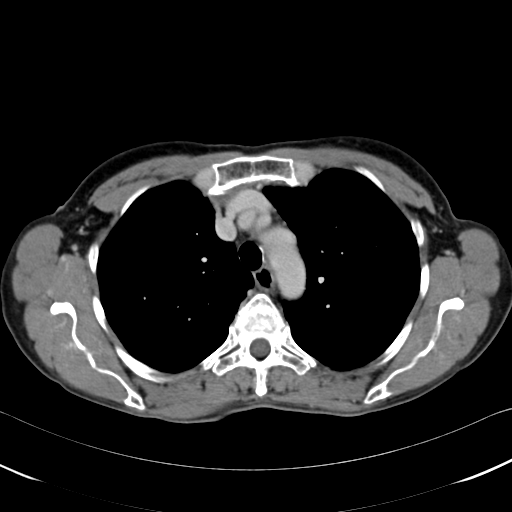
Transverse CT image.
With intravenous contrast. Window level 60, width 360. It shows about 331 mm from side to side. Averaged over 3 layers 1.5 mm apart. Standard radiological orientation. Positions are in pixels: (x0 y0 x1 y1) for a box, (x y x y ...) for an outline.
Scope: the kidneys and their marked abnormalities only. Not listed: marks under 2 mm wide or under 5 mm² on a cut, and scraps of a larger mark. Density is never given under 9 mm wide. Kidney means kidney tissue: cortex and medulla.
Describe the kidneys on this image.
This slice is roughly 19 cm above the level of the kidneys and shows no kidney.